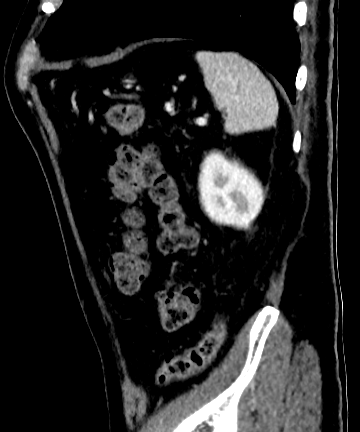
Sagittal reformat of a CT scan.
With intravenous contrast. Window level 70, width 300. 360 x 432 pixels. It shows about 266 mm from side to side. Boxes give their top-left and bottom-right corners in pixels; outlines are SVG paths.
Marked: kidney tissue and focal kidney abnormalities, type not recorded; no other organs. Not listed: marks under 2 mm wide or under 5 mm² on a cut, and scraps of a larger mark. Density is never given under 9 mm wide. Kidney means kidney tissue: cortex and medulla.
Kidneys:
Left kidney tissue: x1=198 y1=151 x2=266 y2=229.
No focal lesion is recorded in the left kidney on this cut.